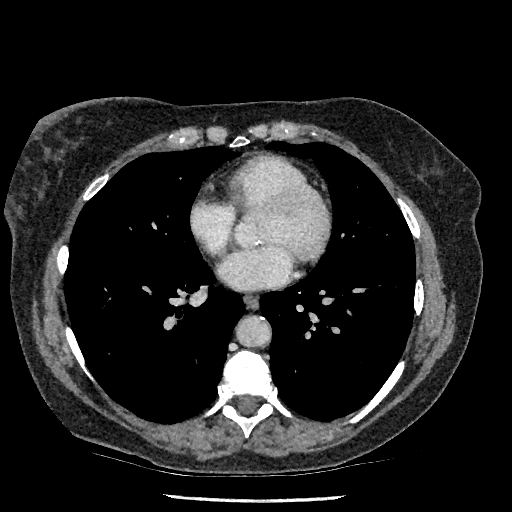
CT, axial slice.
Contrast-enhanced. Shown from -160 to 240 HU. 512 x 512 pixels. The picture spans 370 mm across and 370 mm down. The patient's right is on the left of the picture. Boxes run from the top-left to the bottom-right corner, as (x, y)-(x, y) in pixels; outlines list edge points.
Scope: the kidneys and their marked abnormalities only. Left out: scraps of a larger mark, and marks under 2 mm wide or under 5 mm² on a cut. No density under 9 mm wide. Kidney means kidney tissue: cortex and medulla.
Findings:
No kidney is on this slice, which lies about 11 cm above the level of the kidneys.